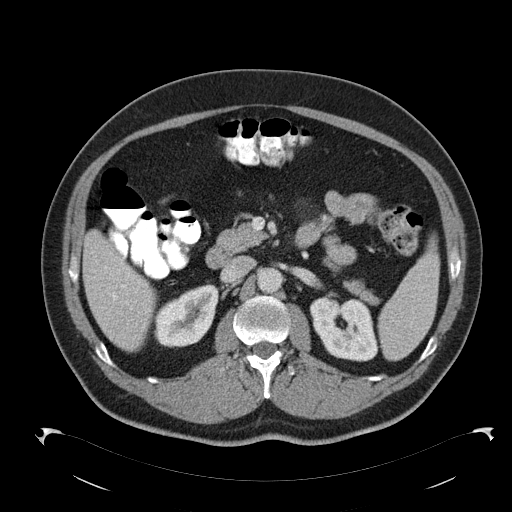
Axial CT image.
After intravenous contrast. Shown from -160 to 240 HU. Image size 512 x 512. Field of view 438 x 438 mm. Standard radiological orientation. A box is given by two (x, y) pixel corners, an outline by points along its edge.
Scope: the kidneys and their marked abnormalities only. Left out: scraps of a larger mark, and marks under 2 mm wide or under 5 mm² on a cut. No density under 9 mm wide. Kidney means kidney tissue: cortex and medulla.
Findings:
The right renal parenchyma is at (154, 283)-(221, 349); the slice crosses its upper pole. Left kidney tissue: (308, 297)-(379, 363).
No focal lesion is recorded in either kidney on this cut.